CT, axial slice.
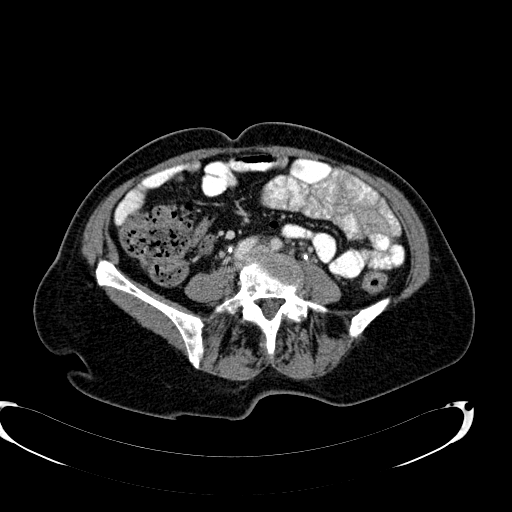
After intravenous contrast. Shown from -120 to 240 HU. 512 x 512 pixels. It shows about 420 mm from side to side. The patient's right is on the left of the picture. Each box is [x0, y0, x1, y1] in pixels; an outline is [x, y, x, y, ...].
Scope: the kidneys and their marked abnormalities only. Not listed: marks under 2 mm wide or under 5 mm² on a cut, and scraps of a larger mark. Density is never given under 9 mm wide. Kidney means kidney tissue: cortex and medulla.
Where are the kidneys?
The slice lies below the level of the kidneys, by about 4 cm; no kidney tissue is cut.
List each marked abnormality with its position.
None.